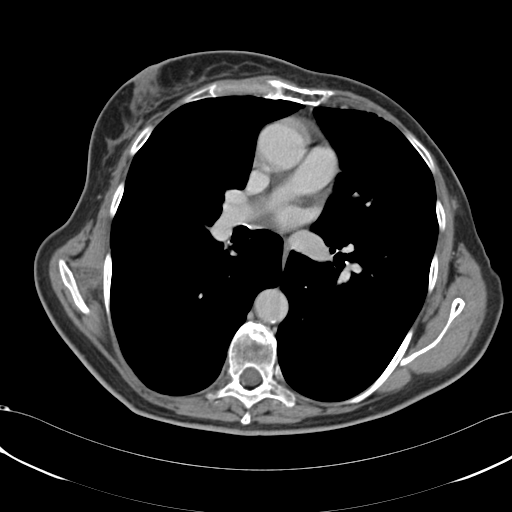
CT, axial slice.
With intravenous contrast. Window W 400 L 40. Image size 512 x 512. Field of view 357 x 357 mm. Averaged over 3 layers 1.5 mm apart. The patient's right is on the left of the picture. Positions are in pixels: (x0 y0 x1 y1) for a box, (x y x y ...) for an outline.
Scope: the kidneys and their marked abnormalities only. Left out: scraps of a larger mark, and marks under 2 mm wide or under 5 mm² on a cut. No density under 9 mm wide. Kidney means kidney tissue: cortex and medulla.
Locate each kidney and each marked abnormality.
No kidney is on this slice, which lies about 16 cm above the level of the kidneys.